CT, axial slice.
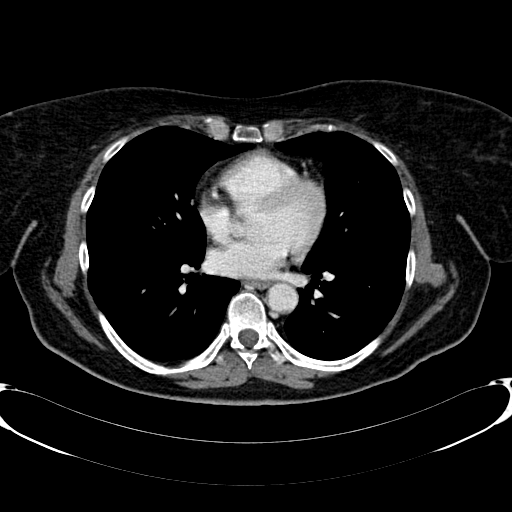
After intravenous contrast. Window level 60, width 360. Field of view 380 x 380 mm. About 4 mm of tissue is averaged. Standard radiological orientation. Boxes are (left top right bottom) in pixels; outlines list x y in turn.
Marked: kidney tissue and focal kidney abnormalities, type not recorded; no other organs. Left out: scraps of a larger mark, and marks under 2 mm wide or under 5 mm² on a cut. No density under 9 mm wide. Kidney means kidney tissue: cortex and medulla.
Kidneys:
This slice is roughly 12 cm above the level of the kidney and shows no kidney.